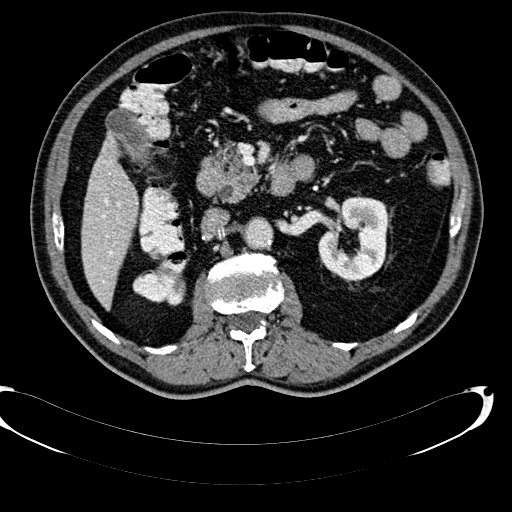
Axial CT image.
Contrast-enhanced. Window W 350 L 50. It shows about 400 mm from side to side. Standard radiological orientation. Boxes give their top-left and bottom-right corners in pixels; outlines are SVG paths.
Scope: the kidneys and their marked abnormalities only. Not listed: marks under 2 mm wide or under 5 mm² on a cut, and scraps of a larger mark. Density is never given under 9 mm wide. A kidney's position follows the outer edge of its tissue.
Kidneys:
The right renal fossa holds no kidney. The left renal parenchyma is at x1=317 y1=195 x2=390 y2=282.
The left kidney shows no marked abnormality here.